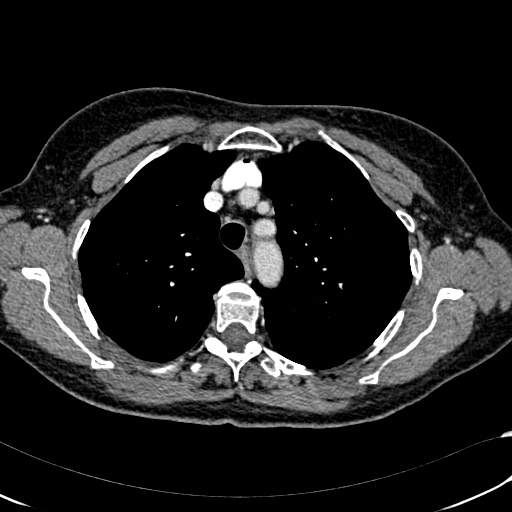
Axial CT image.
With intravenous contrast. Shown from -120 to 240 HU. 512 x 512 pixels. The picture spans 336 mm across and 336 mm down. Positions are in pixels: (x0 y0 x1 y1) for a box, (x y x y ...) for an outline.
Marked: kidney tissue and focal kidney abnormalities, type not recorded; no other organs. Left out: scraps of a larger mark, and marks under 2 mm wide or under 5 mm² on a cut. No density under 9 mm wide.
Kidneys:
No kidney is on this slice, which lies roughly 20 cm above the level of the kidneys.